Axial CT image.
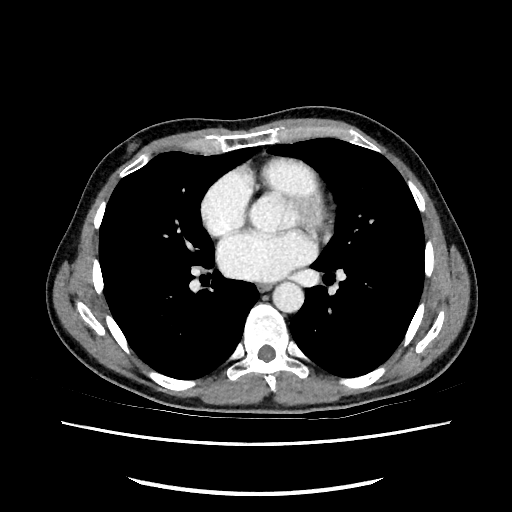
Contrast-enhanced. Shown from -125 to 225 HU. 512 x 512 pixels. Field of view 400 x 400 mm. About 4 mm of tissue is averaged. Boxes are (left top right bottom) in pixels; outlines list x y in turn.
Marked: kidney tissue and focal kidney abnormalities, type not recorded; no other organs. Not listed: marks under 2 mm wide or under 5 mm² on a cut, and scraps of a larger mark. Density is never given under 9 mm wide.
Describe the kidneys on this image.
The slice lies above the level of the kidneys, by about 13 cm; no kidney tissue is cut.